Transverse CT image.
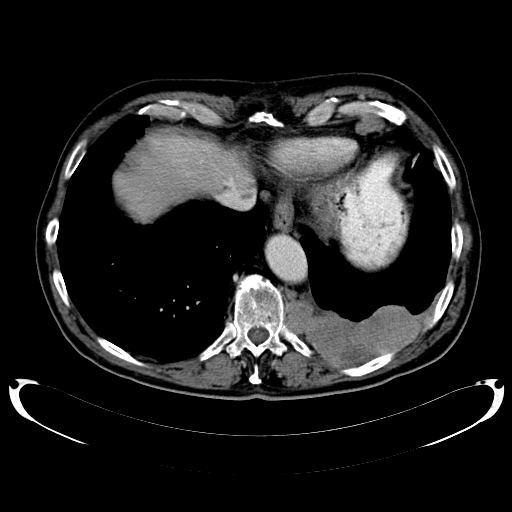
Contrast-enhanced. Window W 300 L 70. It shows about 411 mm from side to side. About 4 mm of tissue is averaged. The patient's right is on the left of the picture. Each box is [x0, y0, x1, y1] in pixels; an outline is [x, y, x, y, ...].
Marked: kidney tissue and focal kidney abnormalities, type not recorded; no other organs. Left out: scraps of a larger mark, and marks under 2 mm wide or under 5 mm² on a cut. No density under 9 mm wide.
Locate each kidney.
The slice lies above the level of the kidneys, by about 5 cm; no kidney tissue is cut.
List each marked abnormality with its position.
None.